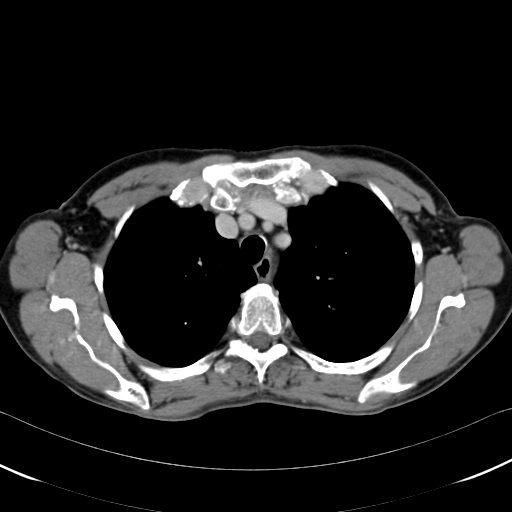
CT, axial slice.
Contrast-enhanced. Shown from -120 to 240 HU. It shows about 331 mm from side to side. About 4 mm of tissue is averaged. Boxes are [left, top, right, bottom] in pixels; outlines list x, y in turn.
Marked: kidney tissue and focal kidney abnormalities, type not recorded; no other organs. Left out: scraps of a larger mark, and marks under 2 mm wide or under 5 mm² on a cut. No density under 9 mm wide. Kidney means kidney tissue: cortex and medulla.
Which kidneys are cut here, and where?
No kidney is on this slice, which lies roughly 20 cm above the level of the kidneys.
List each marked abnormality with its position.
None.